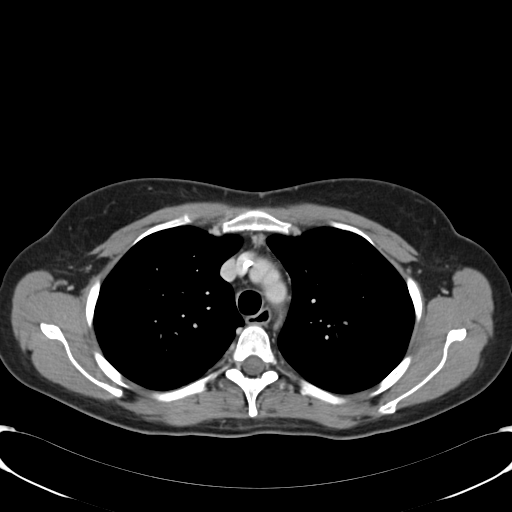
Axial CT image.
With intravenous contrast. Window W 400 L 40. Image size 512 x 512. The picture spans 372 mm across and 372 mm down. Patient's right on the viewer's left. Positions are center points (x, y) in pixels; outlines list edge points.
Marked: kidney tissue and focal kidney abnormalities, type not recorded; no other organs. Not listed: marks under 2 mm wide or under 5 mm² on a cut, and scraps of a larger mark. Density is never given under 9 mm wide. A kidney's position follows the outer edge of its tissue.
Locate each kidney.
No kidney is on this slice, which lies about 16 cm above the level of the kidneys.
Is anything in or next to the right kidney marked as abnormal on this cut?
No.
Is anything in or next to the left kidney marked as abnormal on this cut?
No.